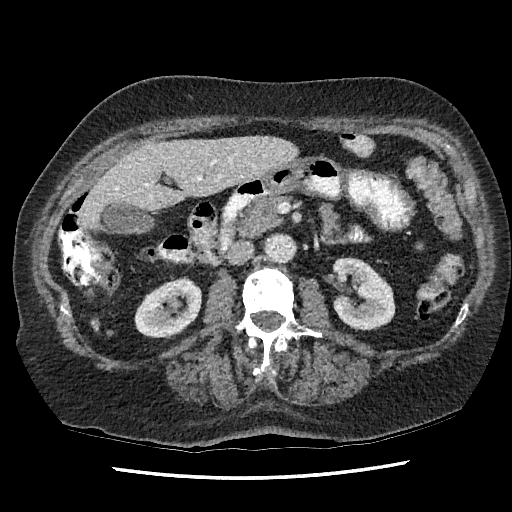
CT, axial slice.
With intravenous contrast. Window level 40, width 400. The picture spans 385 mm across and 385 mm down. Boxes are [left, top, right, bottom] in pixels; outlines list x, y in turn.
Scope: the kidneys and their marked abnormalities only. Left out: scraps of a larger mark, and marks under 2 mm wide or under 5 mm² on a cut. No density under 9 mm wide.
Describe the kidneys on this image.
Right kidney tissue: [133, 277, 204, 339], cut through its lower pole. The left renal parenchyma is at [331, 257, 397, 332], cut through its interpolar region.
No focal abnormality is marked in either kidney on this image.